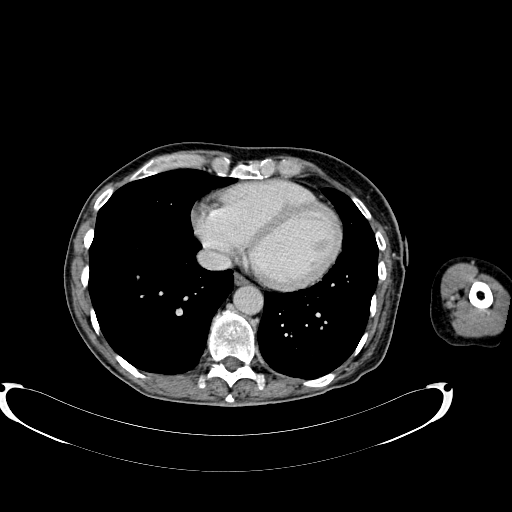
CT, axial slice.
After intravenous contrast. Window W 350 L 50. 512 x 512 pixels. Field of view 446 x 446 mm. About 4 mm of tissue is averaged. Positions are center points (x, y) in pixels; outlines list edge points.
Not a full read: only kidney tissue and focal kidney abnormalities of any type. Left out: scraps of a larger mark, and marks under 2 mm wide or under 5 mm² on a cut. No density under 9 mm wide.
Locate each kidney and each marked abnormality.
The slice lies above the level of the kidneys, by about 8 cm; no kidney tissue is cut.